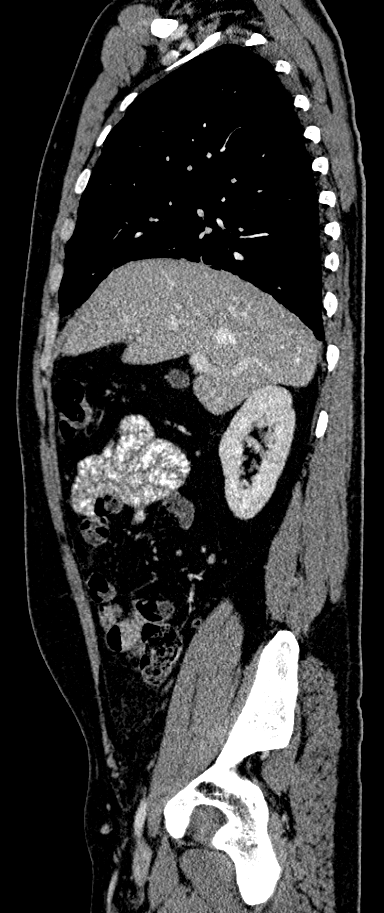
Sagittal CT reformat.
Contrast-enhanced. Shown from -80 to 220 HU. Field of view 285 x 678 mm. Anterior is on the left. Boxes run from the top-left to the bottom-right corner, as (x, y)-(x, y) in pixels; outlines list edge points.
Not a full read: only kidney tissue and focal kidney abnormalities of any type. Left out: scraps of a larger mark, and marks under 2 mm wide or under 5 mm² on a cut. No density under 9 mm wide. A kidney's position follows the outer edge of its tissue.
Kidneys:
Right kidney tissue: (217, 386)-(298, 522).
No focal abnormality is recorded in the right kidney on this cut.